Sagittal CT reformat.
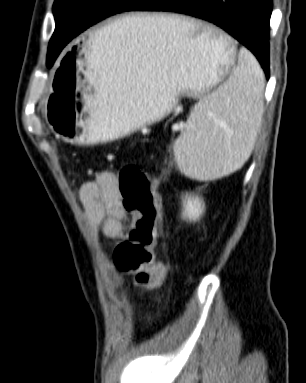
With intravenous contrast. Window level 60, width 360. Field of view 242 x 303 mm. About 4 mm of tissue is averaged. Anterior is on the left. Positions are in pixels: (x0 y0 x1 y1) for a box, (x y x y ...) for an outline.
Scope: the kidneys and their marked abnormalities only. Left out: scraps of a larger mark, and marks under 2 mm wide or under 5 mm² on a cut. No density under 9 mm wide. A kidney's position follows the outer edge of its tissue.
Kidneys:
The left renal parenchyma is at (180 194 207 224).
No focal lesion is recorded in the left kidney on this cut.